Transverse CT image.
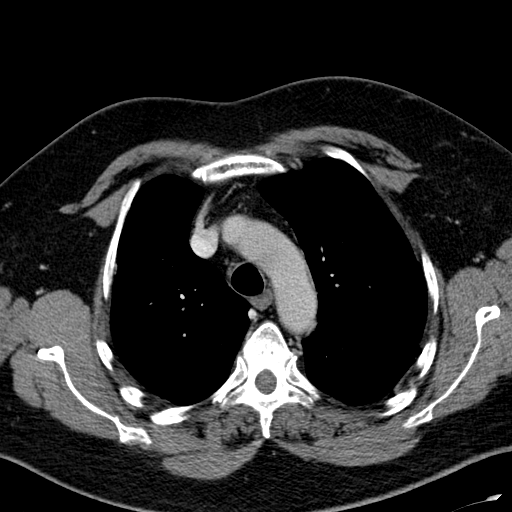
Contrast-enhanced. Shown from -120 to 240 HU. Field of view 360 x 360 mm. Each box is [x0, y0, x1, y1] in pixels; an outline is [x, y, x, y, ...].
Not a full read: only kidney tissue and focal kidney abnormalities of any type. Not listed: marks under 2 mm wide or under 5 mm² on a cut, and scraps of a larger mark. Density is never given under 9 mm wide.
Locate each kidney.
This slice is about 20 cm above the level of the kidneys and shows no kidney.
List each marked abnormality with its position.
None.